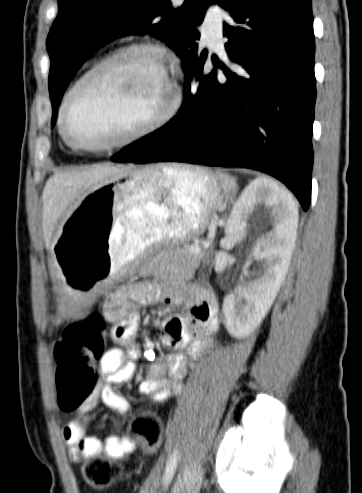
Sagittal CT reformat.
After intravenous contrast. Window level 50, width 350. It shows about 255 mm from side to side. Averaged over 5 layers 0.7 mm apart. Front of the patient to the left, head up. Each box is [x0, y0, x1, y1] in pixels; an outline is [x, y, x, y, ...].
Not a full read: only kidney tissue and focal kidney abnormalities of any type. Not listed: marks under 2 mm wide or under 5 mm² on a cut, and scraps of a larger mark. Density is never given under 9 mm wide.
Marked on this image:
The left renal parenchyma is at [220, 175, 300, 340].
- Abnormality of the left kidney, anterior lower third, 6 x 5 mm, at [218, 313, 227, 323].